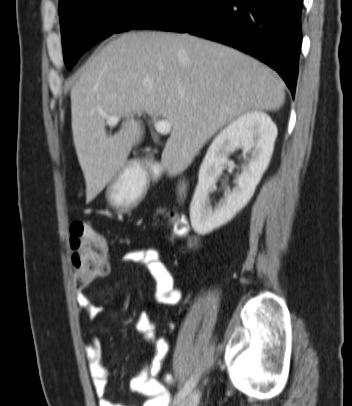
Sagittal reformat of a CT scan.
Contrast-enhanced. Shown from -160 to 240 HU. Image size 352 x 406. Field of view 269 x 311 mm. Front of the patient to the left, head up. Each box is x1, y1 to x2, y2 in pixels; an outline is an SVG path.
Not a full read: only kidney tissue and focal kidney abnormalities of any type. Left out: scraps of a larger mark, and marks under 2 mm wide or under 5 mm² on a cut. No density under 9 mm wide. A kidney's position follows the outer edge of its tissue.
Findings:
The right renal parenchyma is at x1=188 y1=111 x2=279 y2=237.
The right kidney shows no marked lesion here.